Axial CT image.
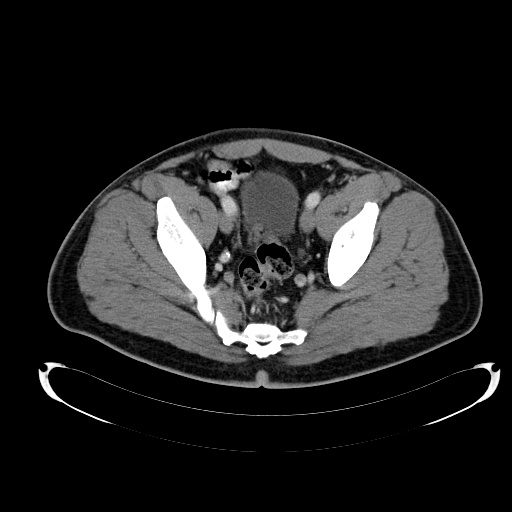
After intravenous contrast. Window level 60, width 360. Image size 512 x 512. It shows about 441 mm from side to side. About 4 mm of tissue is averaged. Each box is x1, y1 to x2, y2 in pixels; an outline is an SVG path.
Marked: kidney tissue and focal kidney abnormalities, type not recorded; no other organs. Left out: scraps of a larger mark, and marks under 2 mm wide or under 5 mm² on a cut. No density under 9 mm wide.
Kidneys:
This slice is roughly 12 cm below the level of the kidneys and shows no kidney.